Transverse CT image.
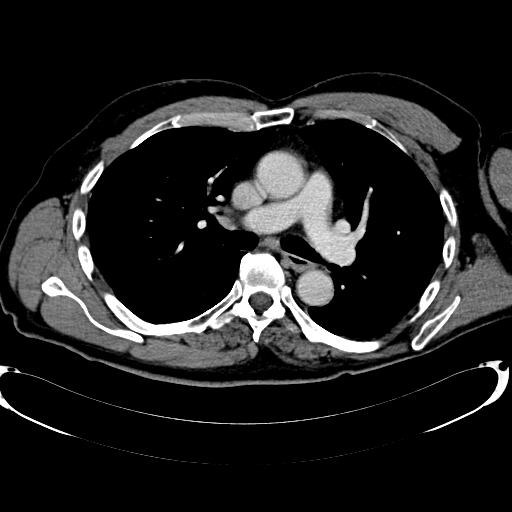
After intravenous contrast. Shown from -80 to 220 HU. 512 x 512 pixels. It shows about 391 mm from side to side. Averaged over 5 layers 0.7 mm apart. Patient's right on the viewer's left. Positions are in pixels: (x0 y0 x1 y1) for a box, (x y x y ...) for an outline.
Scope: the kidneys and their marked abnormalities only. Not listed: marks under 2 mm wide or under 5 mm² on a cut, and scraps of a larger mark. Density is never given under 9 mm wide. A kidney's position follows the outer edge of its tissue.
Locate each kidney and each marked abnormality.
No kidney is on this slice, which lies about 17 cm above the level of the kidneys.